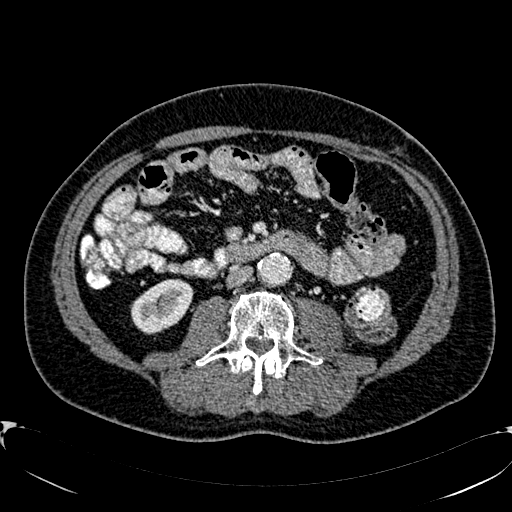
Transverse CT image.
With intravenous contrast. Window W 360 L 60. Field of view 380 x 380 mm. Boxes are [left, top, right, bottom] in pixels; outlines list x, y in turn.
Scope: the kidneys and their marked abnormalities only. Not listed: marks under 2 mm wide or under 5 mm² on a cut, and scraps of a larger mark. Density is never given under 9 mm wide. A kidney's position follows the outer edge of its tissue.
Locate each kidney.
Right kidney [130, 278, 193, 334]; the slice crosses its lower third. The left kidney is not seen on this cut.
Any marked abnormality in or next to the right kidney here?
No. No focal abnormality is marked in the right kidney on this image.
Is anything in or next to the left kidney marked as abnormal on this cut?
No.